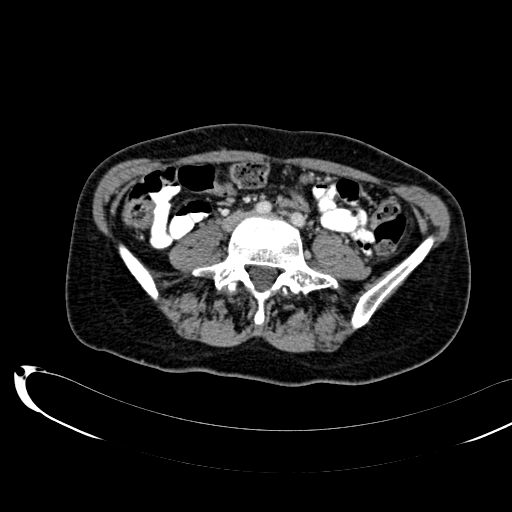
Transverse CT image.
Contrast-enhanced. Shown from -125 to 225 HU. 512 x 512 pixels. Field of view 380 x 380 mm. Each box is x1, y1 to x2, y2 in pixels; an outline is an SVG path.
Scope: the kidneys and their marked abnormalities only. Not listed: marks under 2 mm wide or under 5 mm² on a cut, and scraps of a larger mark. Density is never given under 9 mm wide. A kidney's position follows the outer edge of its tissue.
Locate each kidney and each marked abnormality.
No kidney is on this slice, which lies roughly 5 cm below the level of the kidneys.